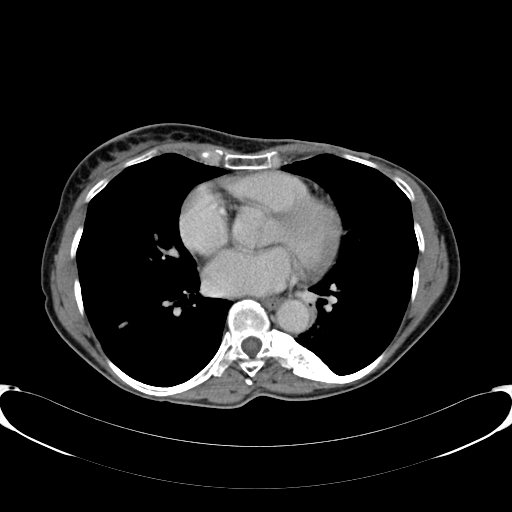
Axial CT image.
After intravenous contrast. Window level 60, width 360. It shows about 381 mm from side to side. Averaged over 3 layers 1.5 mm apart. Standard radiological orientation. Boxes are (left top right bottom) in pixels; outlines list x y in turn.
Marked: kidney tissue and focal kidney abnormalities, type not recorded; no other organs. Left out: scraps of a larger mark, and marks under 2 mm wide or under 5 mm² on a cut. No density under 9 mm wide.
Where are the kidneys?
This slice is roughly 9 cm above the level of the kidneys and shows no kidney.
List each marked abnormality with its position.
None.